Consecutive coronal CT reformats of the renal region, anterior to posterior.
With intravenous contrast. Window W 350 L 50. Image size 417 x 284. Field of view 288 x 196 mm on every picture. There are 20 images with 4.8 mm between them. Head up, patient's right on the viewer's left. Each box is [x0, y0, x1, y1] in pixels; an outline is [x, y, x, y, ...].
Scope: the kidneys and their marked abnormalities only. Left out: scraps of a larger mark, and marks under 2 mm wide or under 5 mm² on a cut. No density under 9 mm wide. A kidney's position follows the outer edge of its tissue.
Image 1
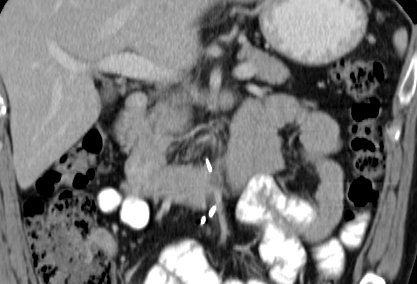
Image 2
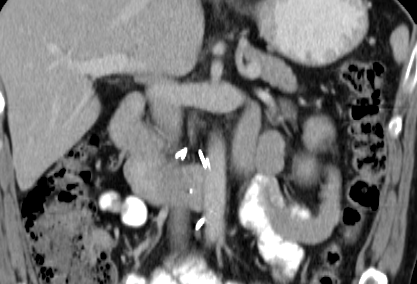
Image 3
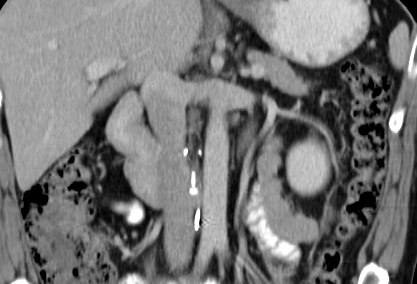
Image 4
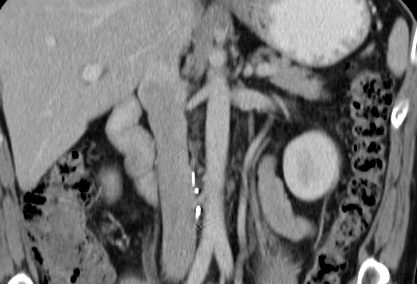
Left kidney: first seen on image 2. Right kidney: first seen on image 4. Image 3: left kidney [285, 139, 331, 195]. No focal abnormality is marked on images 1 to 4.
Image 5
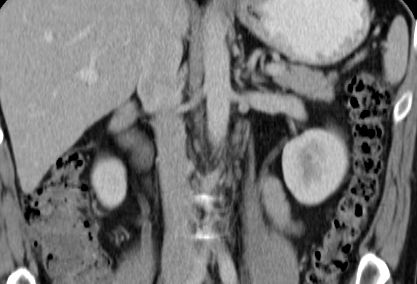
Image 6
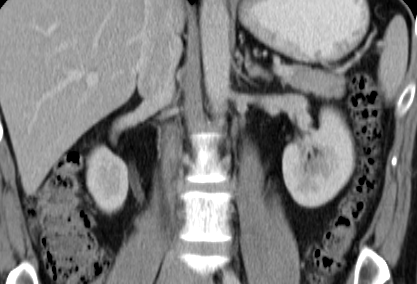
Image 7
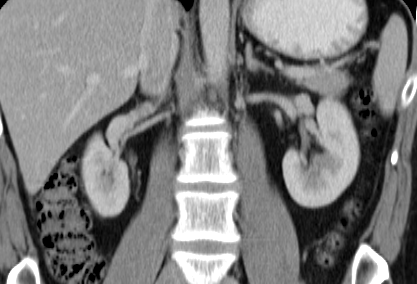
Image 7: right kidney [81, 133, 131, 219] and left kidney [280, 94, 361, 210]. No focal abnormality is marked on images 5 to 7.
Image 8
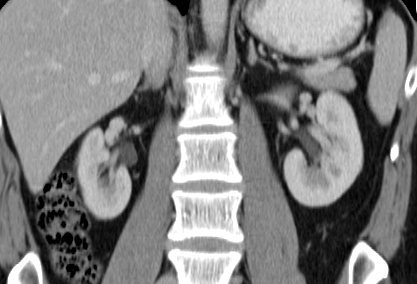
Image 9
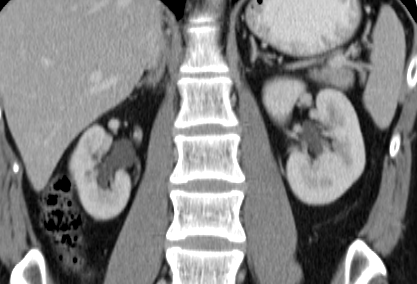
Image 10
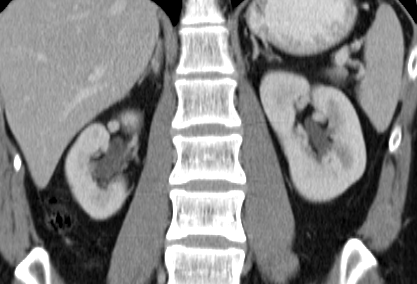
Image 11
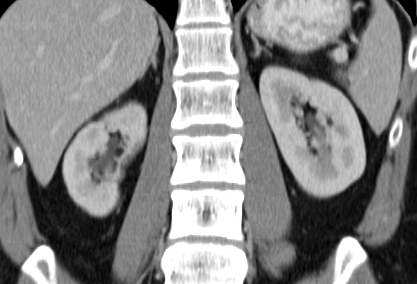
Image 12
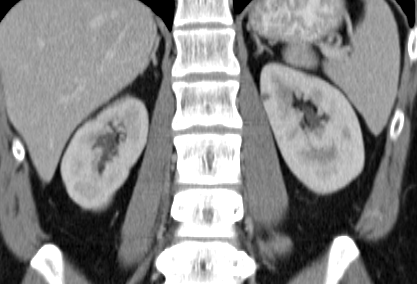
Image 8: right kidney [76, 126, 134, 223]. 6 by 5 mm focal abnormality of the right kidney, anterolateral part, at the junction of the lower pole and mid portion, seen on image 9, [85, 171, 91, 178]. Focal abnormality of the left kidney, medial upper pole, 5 by 4 mm, seen on image 12, [260, 93, 269, 101].
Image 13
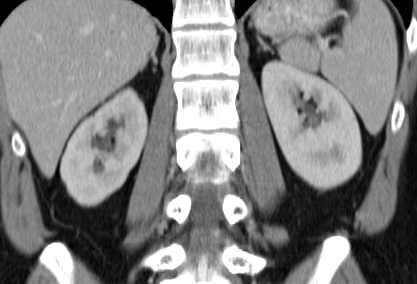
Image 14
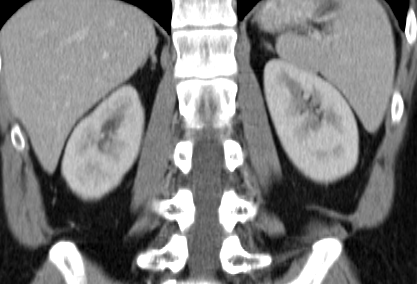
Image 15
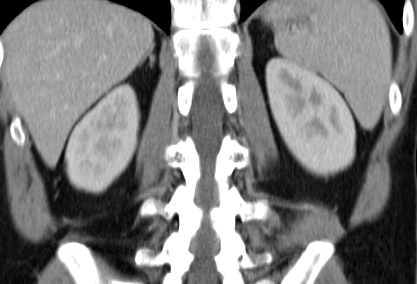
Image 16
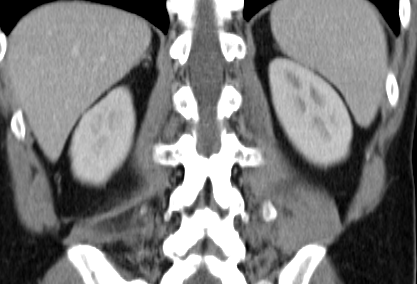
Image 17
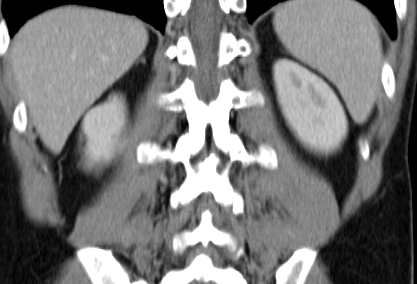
Image 17: right kidney [80, 95, 129, 168] and left kidney [271, 57, 349, 154]. Right kidney: last seen on image 17.
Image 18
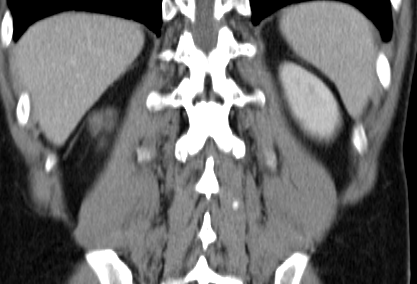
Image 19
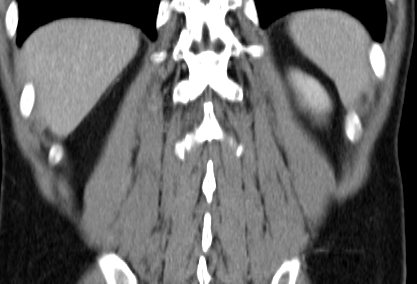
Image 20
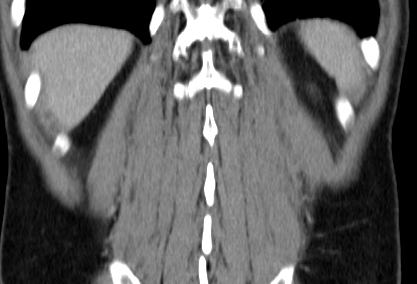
No focal abnormality is marked on images 18 to 20. The left kidney ends on image 19.
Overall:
The right kidney measures about 10 cm from pole to pole (tissue volume about 110 mL), with one marked focal abnormality.
The left kidney measures about 12 cm from pole to pole (tissue volume about 210 mL), with one marked focal abnormality.